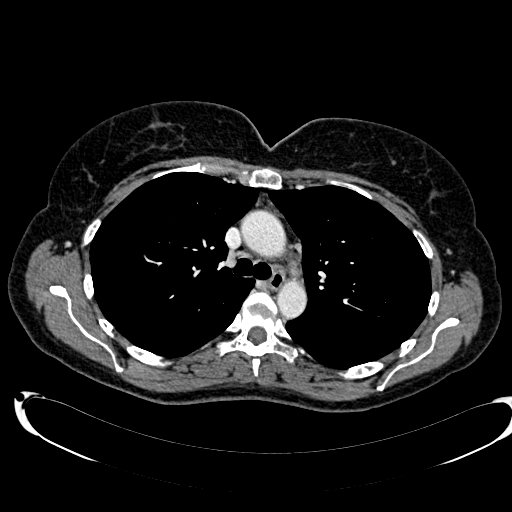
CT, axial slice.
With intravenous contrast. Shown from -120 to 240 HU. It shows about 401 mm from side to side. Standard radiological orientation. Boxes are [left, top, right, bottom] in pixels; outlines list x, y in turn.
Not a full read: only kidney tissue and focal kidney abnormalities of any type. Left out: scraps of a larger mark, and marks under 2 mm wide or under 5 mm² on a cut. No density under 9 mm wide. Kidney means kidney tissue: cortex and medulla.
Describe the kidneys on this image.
No kidney is on this slice, which lies about 19 cm above the level of the kidneys.